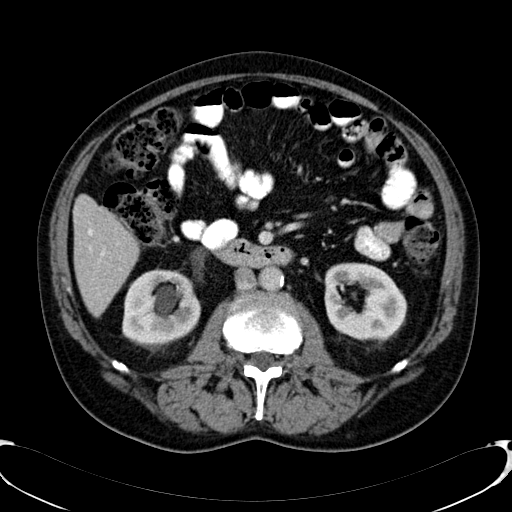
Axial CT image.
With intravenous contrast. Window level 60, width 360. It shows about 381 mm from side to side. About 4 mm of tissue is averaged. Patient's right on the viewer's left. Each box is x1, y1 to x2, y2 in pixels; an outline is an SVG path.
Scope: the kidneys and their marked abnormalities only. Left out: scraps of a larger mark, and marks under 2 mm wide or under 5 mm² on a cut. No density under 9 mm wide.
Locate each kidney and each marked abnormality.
Right kidney x1=120 y1=268 x2=201 y2=347, cut through its interpolar region. The left renal parenchyma is at x1=323 y1=261 x2=409 y2=342.
No lesion is recorded in either kidney on this cut.